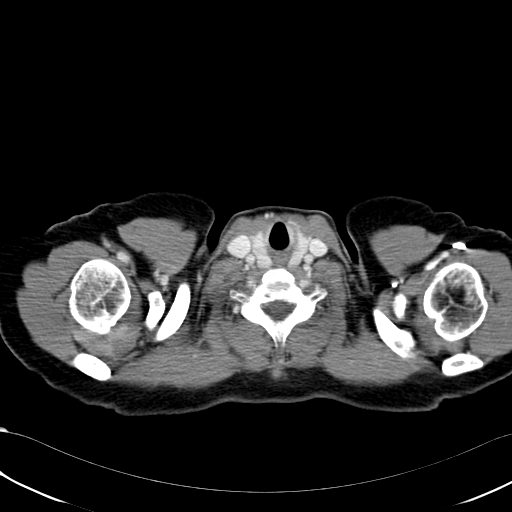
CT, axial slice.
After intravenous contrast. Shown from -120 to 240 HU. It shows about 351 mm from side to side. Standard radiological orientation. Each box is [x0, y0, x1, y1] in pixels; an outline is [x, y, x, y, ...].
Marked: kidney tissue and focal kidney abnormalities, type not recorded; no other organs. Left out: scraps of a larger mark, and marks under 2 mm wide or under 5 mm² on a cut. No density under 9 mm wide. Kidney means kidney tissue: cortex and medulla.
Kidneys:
The slice lies above the level of the kidneys, by about 24 cm; no kidney tissue is cut.